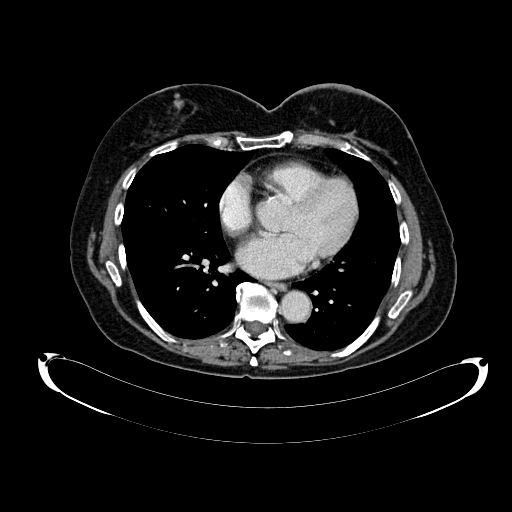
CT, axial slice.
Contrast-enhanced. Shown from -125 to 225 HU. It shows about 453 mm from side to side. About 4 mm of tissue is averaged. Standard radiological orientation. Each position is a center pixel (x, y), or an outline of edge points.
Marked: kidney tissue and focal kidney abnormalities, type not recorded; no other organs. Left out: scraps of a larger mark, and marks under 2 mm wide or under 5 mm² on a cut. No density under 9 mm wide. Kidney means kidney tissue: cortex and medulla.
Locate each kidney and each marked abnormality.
This slice is about 10 cm above the level of the kidneys and shows no kidney.